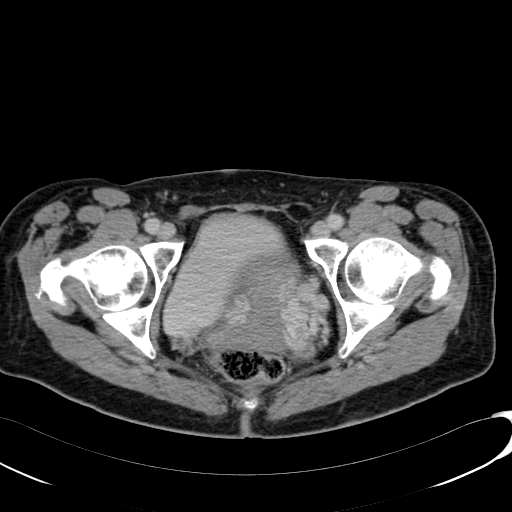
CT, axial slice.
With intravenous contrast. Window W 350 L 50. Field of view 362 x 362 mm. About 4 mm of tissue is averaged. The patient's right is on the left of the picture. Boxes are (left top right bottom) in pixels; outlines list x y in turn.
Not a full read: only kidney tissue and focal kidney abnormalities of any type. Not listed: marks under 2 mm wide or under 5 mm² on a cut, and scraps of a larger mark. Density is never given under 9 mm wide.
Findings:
The slice lies below the level of the kidneys, by about 19 cm; no kidney tissue is cut.